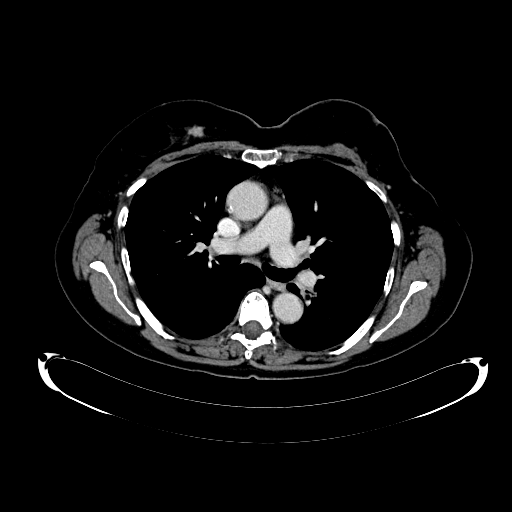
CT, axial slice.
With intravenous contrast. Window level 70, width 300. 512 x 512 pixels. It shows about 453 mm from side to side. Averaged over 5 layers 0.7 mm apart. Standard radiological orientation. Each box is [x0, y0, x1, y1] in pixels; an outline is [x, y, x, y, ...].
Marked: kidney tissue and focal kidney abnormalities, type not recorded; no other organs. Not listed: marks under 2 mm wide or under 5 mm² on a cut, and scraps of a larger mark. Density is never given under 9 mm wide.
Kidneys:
This slice is about 16 cm above the level of the kidneys and shows no kidney.